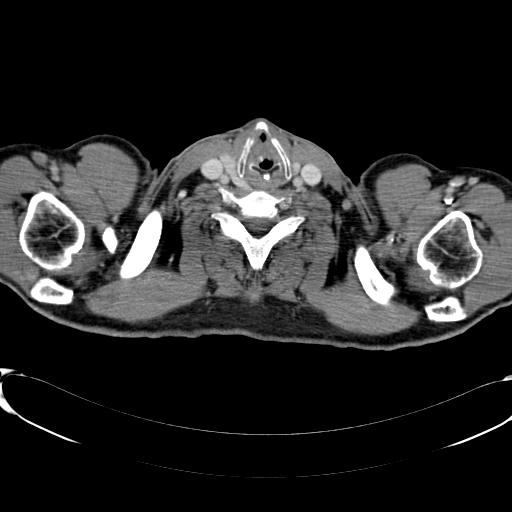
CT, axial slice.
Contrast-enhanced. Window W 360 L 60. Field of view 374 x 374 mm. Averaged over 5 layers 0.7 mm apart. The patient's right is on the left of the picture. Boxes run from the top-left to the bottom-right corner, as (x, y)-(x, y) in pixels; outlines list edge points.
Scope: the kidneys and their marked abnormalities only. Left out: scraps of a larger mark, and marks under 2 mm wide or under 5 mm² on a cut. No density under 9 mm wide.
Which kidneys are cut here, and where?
The slice lies above the level of the kidneys, by roughly 29 cm; no kidney tissue is cut.
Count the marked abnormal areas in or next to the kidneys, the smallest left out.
None.